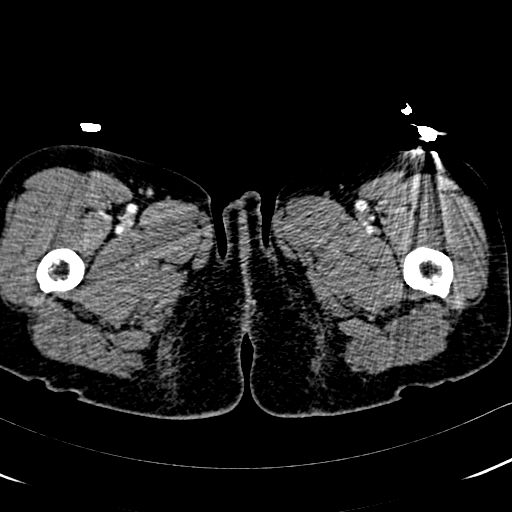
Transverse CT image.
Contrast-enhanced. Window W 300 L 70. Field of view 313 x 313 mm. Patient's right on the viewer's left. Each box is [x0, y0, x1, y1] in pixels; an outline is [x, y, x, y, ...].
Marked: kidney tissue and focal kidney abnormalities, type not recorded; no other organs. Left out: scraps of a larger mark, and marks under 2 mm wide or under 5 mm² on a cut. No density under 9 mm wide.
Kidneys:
No kidney is on this slice, which lies roughly 24 cm below the level of the kidneys.